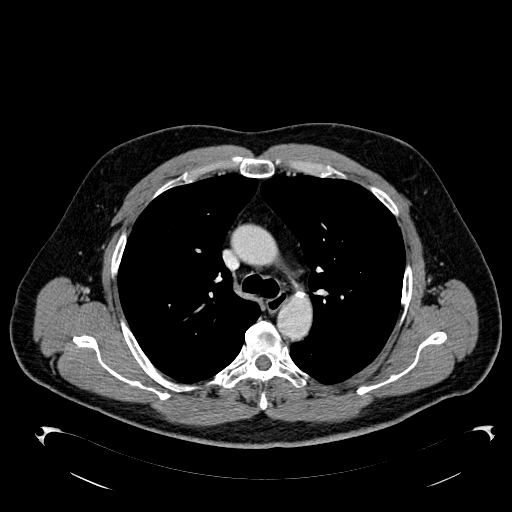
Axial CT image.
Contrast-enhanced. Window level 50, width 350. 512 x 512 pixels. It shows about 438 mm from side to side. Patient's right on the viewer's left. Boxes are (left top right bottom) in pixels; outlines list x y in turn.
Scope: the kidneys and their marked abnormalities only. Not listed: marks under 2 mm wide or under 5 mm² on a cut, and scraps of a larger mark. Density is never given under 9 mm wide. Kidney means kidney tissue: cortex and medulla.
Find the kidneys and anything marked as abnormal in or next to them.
No kidney is on this slice, which lies roughly 19 cm above the level of the kidneys.